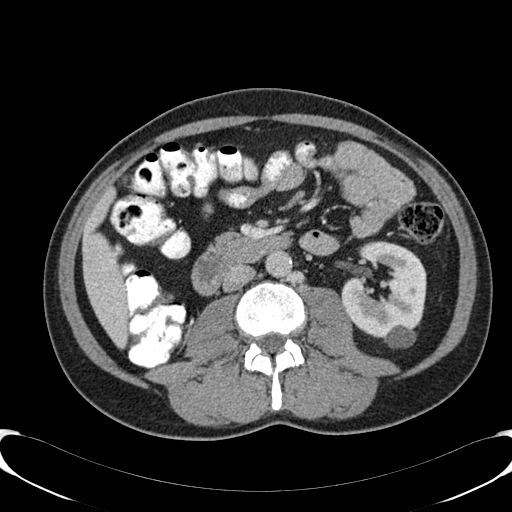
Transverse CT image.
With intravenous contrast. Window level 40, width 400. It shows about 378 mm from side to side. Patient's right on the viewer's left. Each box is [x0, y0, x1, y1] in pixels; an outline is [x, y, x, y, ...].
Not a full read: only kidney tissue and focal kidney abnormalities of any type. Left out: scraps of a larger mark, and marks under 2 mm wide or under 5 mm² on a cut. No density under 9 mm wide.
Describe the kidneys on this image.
The right renal fossa holds no kidney. Left kidney tissue: outline [370, 242, 386, 242, 400, 246, 416, 256, 422, 264, 426, 272, 425, 302, 421, 319, 414, 329, 407, 328, 402, 325, 398, 325, 394, 327, 385, 338, 377, 337, 369, 334, 354, 324, 348, 315, 342, 300, 342, 289, 344, 289, 349, 282, 354, 280, 362, 282, 368, 294, 372, 298, 378, 298, 385, 296, 389, 292, 391, 284, 396, 279, 394, 274, 387, 266, 374, 265, 371, 262, 368, 262, 368, 260, 362, 259, 359, 254, 359, 250, 365, 244]; the slice crosses its interpolar region.
| Finding and side | Description | Size on this cut | Attenuation | Position |
|---|---|---|---|---|
| focal abnormality, left kidney | posterior part | 23 by 18 mm | mean about 20 HU, close to water in density | [384, 324, 416, 349] |